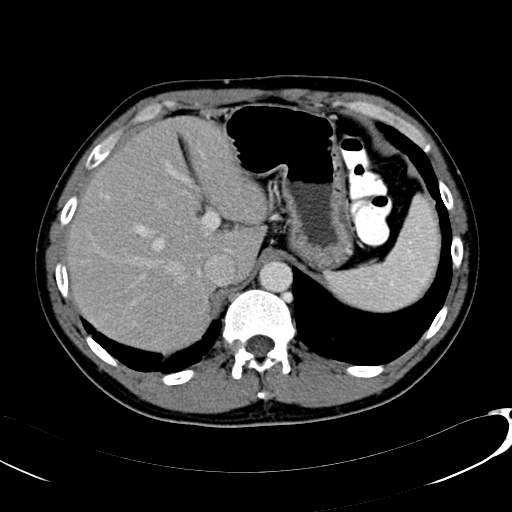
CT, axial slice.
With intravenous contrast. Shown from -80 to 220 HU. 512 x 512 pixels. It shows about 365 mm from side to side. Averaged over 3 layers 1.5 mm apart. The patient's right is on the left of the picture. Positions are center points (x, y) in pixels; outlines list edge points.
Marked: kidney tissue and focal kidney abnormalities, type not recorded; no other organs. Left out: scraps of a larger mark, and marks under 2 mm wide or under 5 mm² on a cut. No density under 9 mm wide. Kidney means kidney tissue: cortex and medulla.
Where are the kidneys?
The slice lies above the level of the kidneys, by less than 3 cm; no kidney tissue is cut.
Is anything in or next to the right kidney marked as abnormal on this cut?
No.
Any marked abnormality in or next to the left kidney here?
No.